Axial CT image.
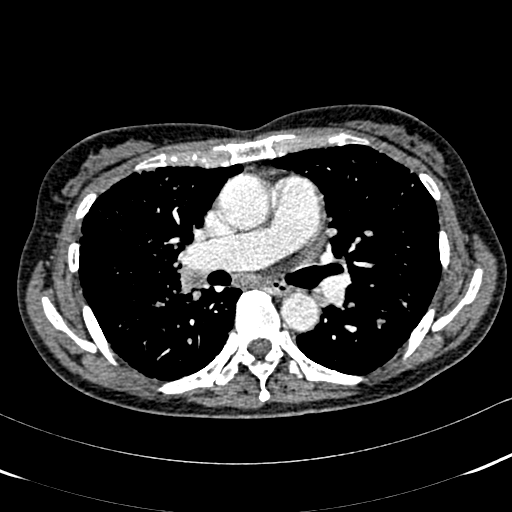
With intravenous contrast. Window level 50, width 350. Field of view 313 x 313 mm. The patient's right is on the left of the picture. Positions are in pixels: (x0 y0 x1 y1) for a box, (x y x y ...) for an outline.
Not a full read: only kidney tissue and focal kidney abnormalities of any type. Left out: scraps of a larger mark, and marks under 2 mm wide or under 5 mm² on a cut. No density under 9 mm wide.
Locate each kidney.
No kidney is on this slice, which lies roughly 12 cm above the level of the kidneys.
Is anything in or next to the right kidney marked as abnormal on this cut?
No.
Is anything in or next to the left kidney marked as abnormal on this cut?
No.